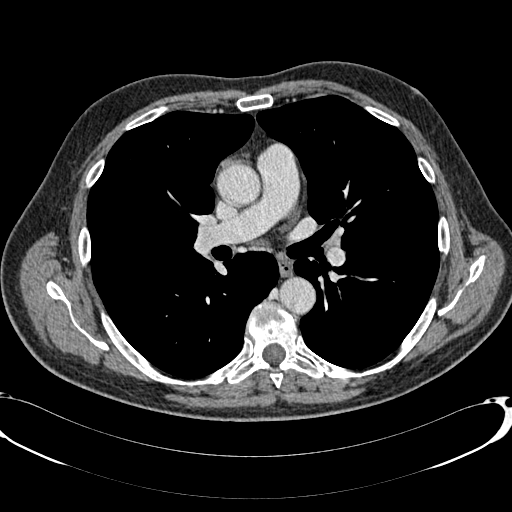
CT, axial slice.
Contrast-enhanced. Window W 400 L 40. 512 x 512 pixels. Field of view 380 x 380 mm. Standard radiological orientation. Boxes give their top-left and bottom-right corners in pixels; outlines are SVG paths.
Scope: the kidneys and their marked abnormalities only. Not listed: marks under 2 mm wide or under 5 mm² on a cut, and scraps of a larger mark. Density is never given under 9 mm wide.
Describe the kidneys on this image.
The slice lies above the level of the kidneys, by roughly 12 cm; no kidney tissue is cut.